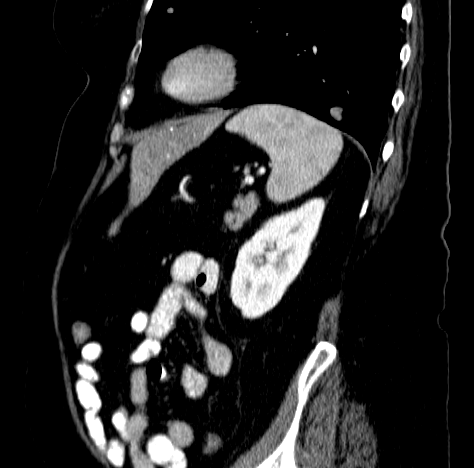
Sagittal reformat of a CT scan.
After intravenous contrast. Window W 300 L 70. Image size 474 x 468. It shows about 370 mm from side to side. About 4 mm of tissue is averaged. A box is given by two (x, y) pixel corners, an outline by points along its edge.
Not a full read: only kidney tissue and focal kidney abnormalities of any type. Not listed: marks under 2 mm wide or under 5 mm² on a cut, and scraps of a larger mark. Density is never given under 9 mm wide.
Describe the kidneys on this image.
Left kidney (228, 196)-(327, 321).